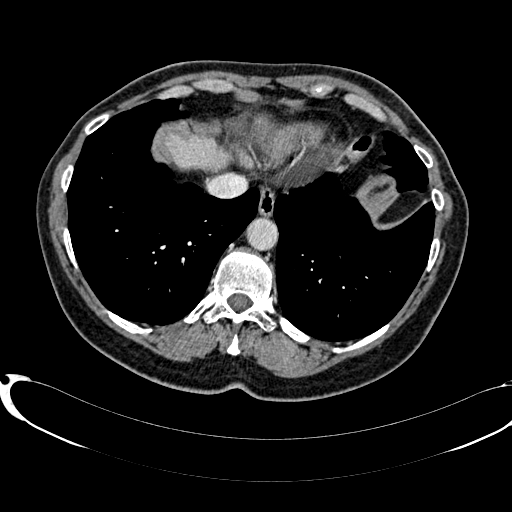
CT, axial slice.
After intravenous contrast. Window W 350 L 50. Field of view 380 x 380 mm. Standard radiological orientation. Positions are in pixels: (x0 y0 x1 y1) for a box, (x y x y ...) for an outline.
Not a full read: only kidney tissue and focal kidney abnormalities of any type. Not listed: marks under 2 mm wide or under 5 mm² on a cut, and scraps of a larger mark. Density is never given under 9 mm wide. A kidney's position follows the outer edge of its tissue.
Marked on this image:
This slice is roughly 7 cm above the level of the kidneys and shows no kidney.